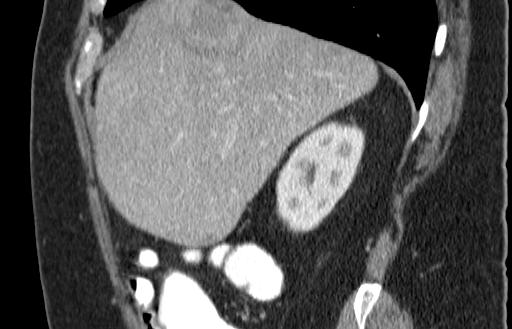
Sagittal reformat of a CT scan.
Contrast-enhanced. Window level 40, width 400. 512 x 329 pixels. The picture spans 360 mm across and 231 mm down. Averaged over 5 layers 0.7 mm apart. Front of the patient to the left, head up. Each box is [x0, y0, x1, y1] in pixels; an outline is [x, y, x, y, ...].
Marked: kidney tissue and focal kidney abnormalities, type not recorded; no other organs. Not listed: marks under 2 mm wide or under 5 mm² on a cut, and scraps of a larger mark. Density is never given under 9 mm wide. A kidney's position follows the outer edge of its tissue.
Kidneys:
The right renal parenchyma is at [275, 121, 366, 234].
No abnormality is recorded in the right kidney on this cut.